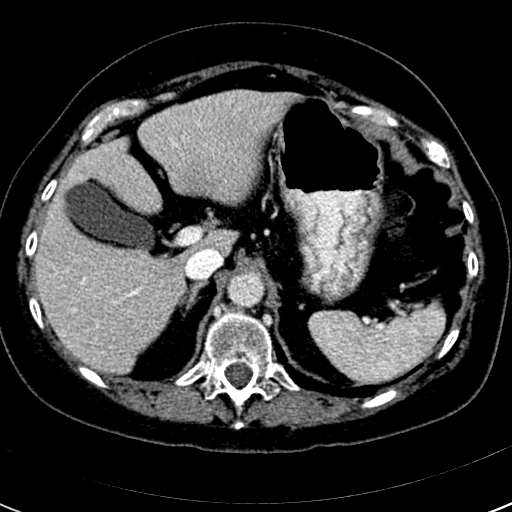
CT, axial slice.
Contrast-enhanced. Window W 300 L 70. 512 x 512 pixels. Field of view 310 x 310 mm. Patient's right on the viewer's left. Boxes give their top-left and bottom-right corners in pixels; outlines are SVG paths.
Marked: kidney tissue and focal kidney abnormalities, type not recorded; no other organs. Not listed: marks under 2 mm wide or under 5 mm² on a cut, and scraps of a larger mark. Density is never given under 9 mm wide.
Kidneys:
No kidney is on this slice, which lies less than 3 cm above the level of the kidneys.